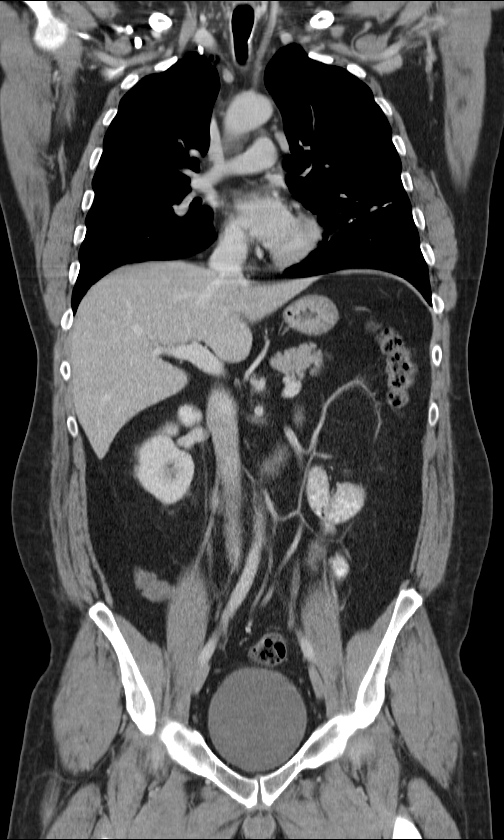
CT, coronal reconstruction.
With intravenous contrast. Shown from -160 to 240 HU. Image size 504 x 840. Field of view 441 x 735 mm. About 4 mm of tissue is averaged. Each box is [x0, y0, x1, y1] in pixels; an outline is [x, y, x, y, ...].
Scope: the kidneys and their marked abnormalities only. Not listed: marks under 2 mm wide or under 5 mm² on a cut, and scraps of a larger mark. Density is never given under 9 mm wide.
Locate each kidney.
Right kidney [134, 422, 196, 507]. No left kidney on this image.
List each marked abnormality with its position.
No focal lesion is recorded in the right kidney on this cut.